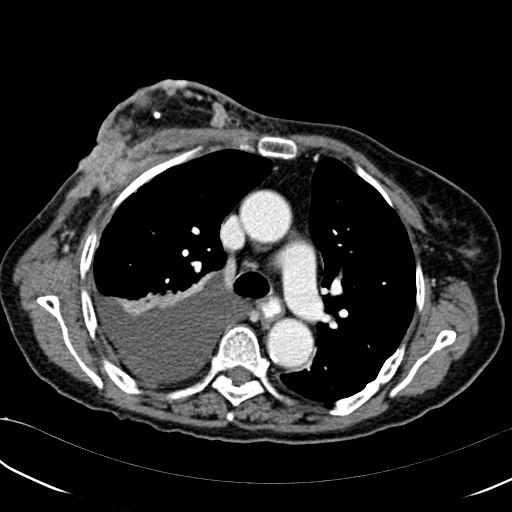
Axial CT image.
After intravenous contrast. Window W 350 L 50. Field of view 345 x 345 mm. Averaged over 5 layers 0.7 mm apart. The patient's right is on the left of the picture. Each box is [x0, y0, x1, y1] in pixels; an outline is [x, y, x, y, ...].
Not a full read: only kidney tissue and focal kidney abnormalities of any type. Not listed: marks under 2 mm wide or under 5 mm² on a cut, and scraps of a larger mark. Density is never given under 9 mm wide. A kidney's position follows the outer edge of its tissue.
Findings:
This slice is roughly 15 cm above the level of the kidney and shows no kidney.